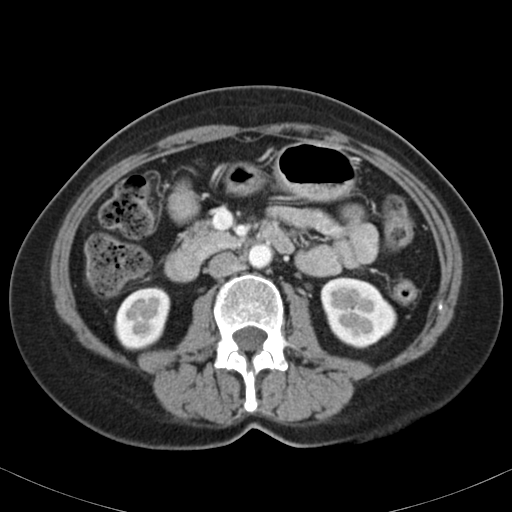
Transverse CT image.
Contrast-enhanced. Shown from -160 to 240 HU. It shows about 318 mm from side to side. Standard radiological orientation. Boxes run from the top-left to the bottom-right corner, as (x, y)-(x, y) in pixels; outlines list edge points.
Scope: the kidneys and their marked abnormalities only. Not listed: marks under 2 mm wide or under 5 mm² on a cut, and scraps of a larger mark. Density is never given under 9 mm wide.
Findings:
Right kidney tissue: outline (145, 288) (162, 289) (166, 292) (169, 297) (169, 312) (167, 315) (163, 331) (157, 341) (145, 347) (131, 348) (124, 346) (121, 343) (116, 331) (116, 316) (118, 309) (126, 297) (136, 291), cut through its lower third. Left kidney tissue: outline (338, 278) (352, 278) (365, 281) (377, 288) (382, 296) (390, 303) (396, 313) (396, 320) (394, 326) (387, 335) (385, 335) (370, 345) (360, 347) (342, 341) (333, 332) (322, 303) (321, 291) (328, 281), cut through its lower third.
No focal abnormality is marked in either kidney on this image.